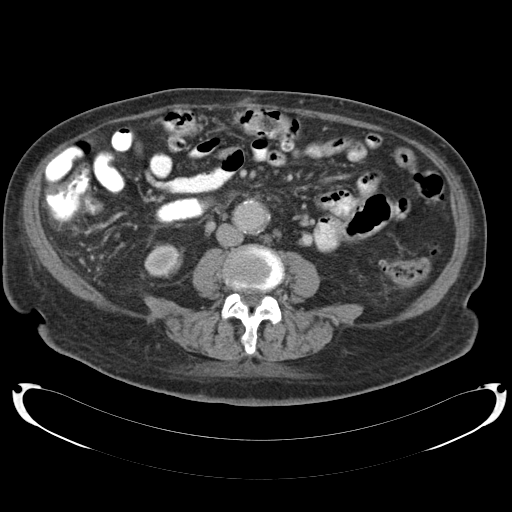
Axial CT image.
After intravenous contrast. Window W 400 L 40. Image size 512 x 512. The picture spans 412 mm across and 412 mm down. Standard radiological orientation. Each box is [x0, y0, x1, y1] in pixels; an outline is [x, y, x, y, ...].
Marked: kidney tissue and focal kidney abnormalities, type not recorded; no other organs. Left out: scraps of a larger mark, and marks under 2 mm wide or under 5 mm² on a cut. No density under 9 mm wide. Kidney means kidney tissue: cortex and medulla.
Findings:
Right kidney tissue: outline [168, 244, 174, 246, 178, 250, 180, 254, 179, 267, 167, 277, 150, 275, 147, 268, 145, 267, 145, 262, 147, 261, 147, 258, 150, 252, 155, 247, 159, 245], at the level of its lower third. The left kidney ends at about this level.
No focal abnormality is marked in the right kidney on this image.